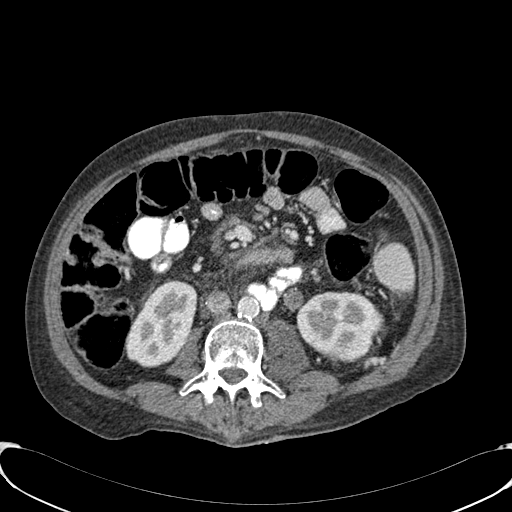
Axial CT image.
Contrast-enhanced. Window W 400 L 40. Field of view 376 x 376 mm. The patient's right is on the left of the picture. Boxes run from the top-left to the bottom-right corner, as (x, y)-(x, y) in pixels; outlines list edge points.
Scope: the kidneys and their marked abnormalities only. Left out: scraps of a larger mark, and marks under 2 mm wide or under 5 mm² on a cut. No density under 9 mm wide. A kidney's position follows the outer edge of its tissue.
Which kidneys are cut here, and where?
The right renal parenchyma is at (125, 280)-(199, 369), at the level of its lower pole. Left kidney tissue: (296, 292)-(380, 362); the slice crosses its lower pole.
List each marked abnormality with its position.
No lesion is recorded in either kidney on this cut.